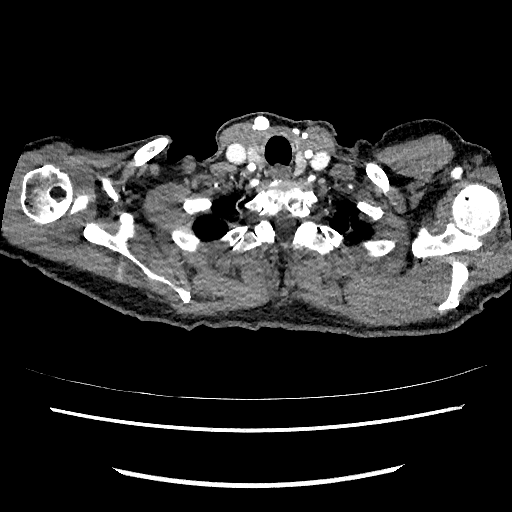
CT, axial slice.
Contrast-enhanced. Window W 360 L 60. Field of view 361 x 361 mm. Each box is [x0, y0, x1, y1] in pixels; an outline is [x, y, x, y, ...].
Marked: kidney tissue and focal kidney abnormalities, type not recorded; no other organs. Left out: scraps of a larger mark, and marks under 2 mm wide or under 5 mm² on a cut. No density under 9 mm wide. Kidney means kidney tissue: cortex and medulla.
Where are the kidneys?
This slice is roughly 22 cm above the level of the kidneys and shows no kidney.
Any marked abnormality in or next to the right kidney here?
No.
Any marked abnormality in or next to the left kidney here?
No.